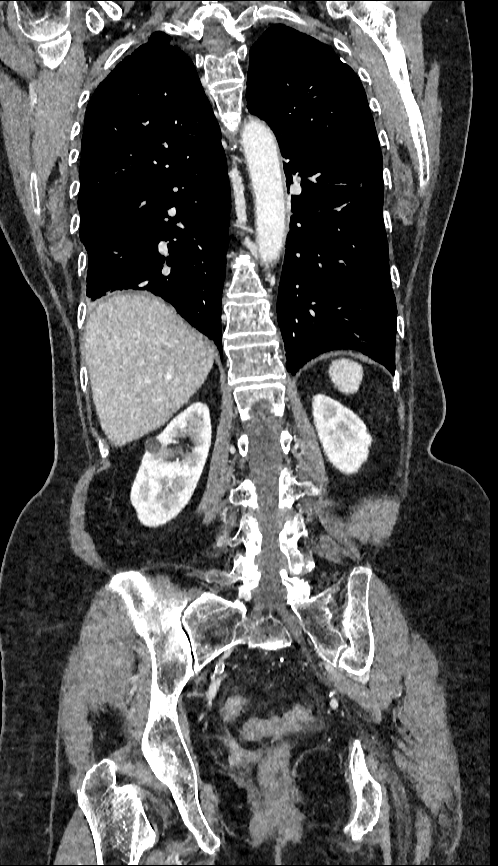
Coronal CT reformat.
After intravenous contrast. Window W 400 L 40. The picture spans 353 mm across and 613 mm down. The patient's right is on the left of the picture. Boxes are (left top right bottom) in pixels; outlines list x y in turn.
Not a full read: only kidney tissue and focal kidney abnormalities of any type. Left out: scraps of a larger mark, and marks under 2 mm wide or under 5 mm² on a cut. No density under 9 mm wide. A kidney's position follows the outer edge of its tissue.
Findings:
Right kidney tissue: outline (197 402 204 403 209 409 209 419 212 425 209 455 204 465 201 476 198 479 196 487 190 496 188 502 177 515 161 525 144 524 141 521 140 516 137 515 137 512 132 505 131 488 132 483 136 478 143 462 145 453 149 452 153 455 162 453 164 451 163 445 156 437 164 430 173 418 176 418 187 408). Left kidney tissue: (311 392 373 473).
Focal lesion of the right kidney, lateral part, 15 x 12 mm, at (144 435 165 456); average density 10 HU, hypodense to the adjacent parenchyma (175 HU).
No focal lesion is recorded in the left kidney on this cut.